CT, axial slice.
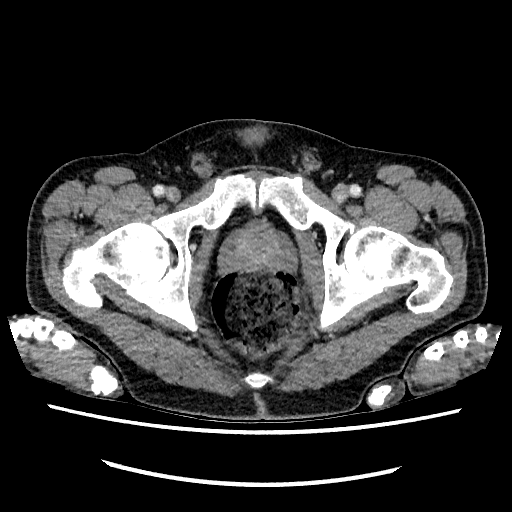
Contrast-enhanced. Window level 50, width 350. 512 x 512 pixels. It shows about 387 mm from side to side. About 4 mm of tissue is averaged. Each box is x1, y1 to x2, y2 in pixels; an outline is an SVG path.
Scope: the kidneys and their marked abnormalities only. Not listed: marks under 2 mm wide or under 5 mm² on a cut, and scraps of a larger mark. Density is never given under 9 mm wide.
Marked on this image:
This slice is roughly 19 cm below the level of the kidney and shows no kidney.